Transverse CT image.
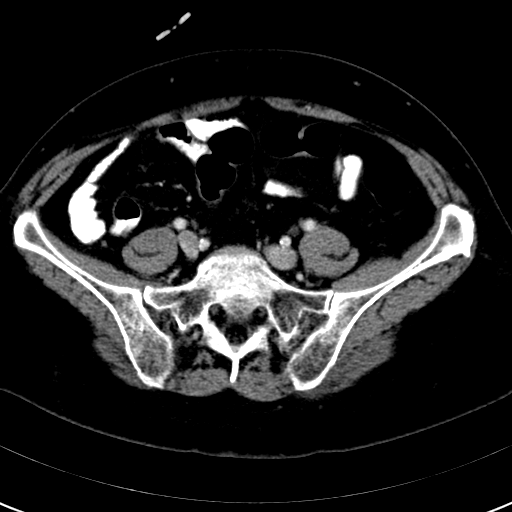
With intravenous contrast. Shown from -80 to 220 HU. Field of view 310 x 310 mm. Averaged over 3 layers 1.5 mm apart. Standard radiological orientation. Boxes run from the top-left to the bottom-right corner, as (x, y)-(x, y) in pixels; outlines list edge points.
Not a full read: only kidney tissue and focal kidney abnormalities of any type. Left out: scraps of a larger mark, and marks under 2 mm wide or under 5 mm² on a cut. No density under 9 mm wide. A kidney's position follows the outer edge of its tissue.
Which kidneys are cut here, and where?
No kidney is on this slice, which lies roughly 10 cm below the level of the kidneys.
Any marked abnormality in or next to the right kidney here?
No.
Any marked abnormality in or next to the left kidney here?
No.